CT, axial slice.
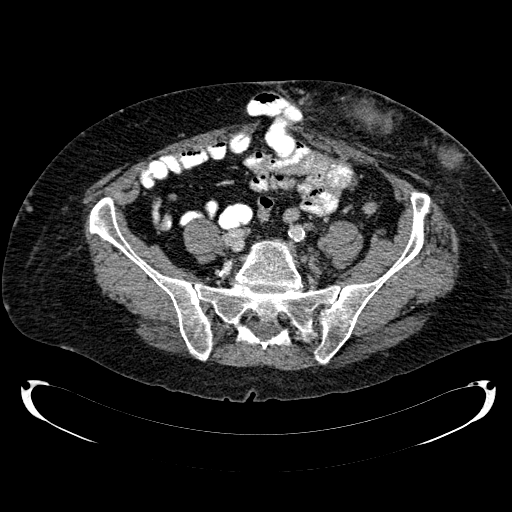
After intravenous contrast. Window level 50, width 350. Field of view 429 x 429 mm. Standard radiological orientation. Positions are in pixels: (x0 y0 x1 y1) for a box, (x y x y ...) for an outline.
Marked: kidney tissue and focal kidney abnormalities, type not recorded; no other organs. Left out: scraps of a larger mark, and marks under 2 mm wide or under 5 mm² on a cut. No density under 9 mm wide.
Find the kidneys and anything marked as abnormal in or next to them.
No kidney is on this slice, which lies about 7 cm below the level of the kidney.